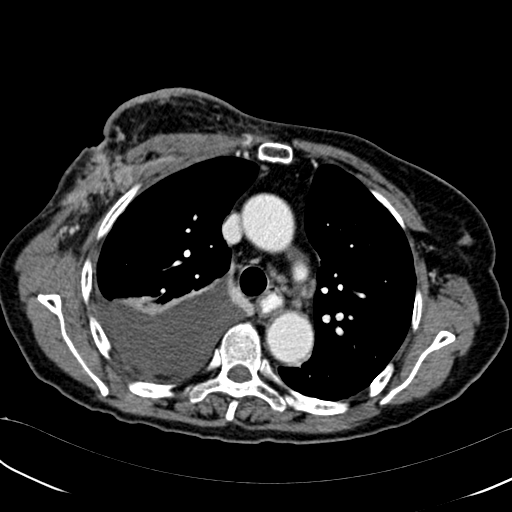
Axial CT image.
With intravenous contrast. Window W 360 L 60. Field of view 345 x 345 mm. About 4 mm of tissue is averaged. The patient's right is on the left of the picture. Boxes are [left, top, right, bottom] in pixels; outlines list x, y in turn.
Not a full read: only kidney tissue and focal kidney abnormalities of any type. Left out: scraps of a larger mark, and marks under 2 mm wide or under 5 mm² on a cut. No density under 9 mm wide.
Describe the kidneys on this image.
This slice is roughly 16 cm above the level of the kidney and shows no kidney.